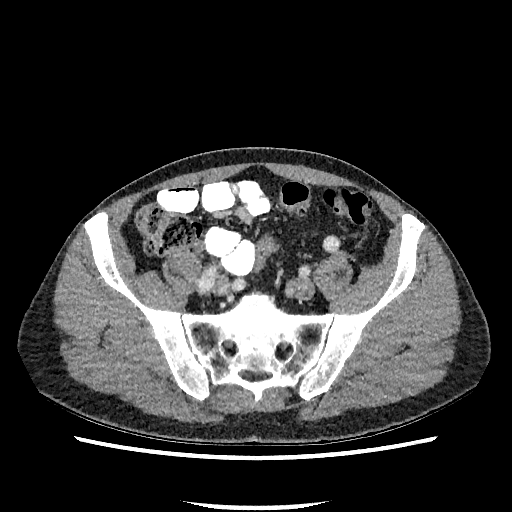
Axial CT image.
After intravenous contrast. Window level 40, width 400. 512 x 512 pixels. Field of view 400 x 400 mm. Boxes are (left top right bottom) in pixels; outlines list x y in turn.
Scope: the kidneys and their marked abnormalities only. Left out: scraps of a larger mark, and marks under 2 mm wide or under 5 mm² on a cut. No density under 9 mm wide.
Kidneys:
The slice lies below the level of the kidneys, by roughly 11 cm; no kidney tissue is cut.